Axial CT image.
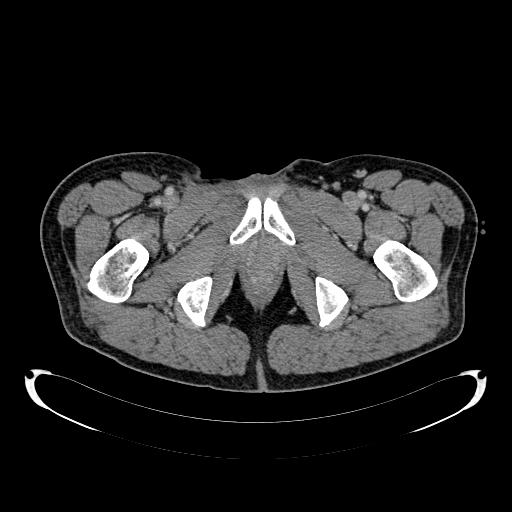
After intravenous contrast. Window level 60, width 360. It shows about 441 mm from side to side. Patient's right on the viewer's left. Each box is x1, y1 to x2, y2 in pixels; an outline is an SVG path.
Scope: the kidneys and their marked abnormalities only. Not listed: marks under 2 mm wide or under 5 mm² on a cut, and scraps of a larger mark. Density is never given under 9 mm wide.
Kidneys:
No kidney is on this slice, which lies roughly 19 cm below the level of the kidneys.